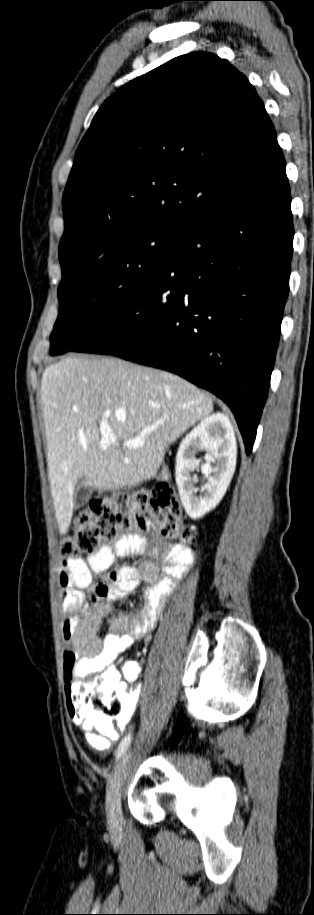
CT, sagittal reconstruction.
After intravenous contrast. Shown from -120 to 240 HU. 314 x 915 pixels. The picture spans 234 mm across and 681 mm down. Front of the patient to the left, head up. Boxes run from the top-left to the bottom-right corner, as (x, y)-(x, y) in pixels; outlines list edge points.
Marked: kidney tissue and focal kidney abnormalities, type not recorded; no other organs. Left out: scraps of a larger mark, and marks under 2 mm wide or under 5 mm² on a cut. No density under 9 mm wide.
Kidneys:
Right kidney tissue: (174, 409)-(240, 522).
No focal abnormality is marked in the right kidney on this image.